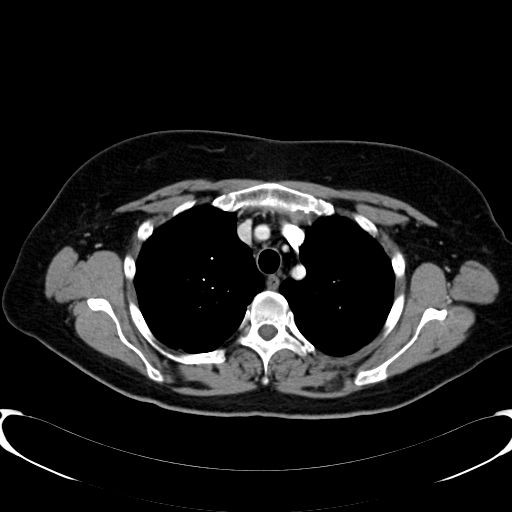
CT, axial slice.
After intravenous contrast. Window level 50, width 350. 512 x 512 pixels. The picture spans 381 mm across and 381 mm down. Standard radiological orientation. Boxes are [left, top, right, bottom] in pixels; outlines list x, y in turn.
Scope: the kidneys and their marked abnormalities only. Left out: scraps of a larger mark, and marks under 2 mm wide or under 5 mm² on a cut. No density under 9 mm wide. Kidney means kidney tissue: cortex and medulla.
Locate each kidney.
No kidney is on this slice, which lies about 23 cm above the level of the kidneys.
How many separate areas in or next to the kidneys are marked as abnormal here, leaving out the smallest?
None.